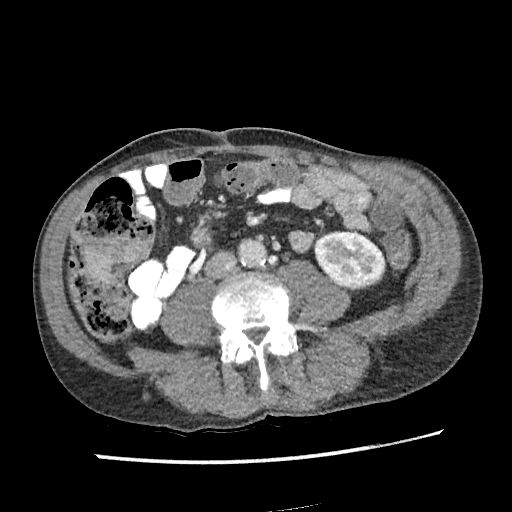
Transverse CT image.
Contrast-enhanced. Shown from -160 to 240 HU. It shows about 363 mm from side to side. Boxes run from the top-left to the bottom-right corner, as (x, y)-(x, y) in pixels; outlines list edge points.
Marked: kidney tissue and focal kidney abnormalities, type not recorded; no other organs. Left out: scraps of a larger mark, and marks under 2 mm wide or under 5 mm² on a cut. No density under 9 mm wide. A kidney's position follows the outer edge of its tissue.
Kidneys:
No right kidney on this image. Left kidney tissue: outline (336, 231) (348, 231) (350, 233) (360, 234) (361, 236) (368, 238) (373, 244) (377, 245) (385, 261) (384, 275) (377, 284) (358, 289) (344, 288) (343, 286) (337, 284) (330, 276) (323, 271) (316, 258) (316, 241) (320, 237); the slice crosses its lower third.
The left kidney shows no marked focal abnormality here.